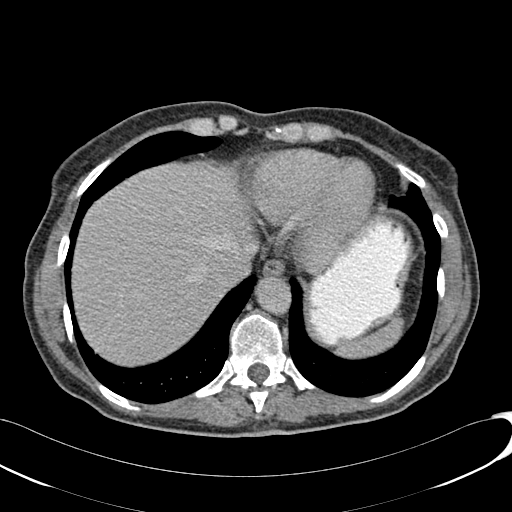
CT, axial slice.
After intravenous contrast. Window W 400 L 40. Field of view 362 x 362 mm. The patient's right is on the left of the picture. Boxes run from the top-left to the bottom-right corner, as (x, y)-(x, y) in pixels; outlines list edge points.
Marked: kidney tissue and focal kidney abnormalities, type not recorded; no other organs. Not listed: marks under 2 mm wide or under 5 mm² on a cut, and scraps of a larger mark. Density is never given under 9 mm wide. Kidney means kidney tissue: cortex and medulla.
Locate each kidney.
The slice lies above the level of the kidneys, by less than 3 cm; no kidney tissue is cut.
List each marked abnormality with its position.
None.